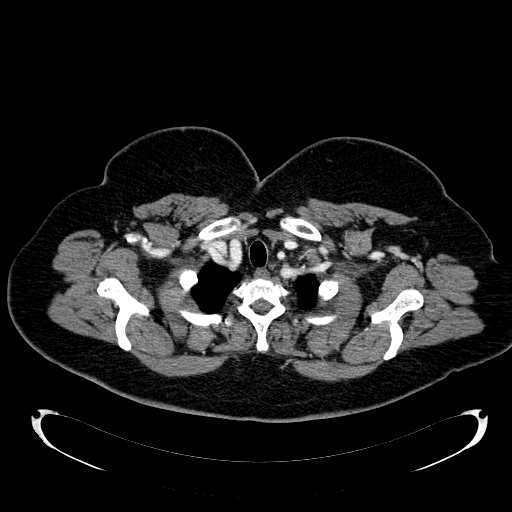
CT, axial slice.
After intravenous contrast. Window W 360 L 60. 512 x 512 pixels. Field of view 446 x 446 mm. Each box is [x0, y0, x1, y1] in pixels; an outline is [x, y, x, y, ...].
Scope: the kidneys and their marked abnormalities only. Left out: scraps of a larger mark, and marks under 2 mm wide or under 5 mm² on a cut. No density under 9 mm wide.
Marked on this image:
No kidney is on this slice, which lies about 25 cm above the level of the kidneys.